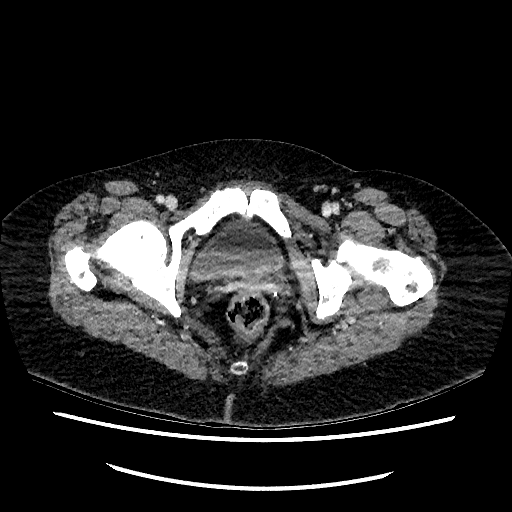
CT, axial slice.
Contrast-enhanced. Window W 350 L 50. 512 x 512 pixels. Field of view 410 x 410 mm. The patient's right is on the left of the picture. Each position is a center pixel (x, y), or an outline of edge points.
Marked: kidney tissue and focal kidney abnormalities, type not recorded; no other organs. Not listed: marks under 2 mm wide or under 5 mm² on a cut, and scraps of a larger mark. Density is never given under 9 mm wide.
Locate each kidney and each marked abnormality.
This slice is about 14 cm below the level of the kidneys and shows no kidney.